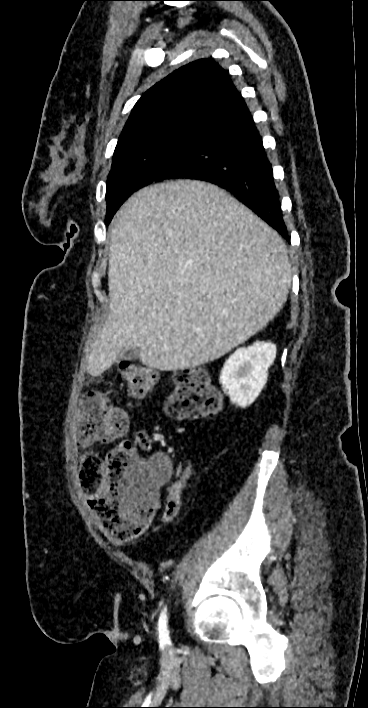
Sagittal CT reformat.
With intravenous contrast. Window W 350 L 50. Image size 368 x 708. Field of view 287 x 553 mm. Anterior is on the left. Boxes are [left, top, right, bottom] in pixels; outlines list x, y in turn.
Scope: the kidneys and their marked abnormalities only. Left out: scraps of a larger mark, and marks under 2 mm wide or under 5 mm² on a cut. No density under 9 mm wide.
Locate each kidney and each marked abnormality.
Right kidney [218, 340, 278, 409].
The right kidney shows no marked focal abnormality here.